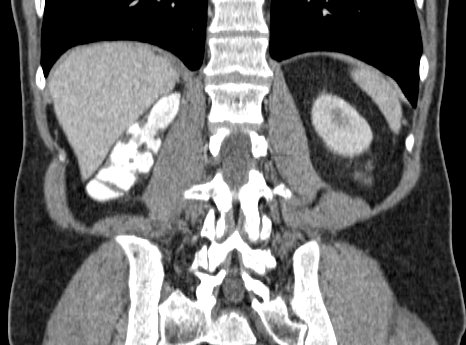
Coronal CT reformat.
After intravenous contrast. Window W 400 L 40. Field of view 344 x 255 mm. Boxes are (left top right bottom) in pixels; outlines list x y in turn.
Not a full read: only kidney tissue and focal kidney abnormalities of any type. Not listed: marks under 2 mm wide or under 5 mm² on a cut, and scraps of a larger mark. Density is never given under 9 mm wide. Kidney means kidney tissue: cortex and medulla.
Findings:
The right kidney is not seen on this cut. Left kidney (310 92 374 158).
[{"finding": "focal lesion", "kidney": "left", "notes": "only its edge is cut here", "location": "(354 167 374 182)"}]